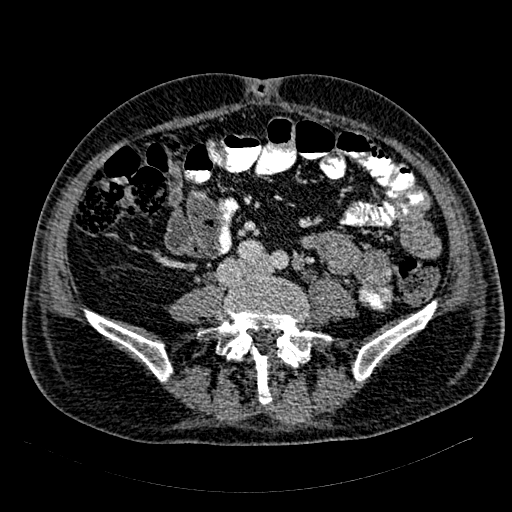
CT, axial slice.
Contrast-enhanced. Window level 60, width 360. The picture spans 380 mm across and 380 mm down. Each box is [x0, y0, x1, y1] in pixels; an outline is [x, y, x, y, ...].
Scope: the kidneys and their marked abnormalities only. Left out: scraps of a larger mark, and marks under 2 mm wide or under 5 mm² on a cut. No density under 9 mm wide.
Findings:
No kidney is on this slice, which lies less than 3 cm below the level of the kidneys.